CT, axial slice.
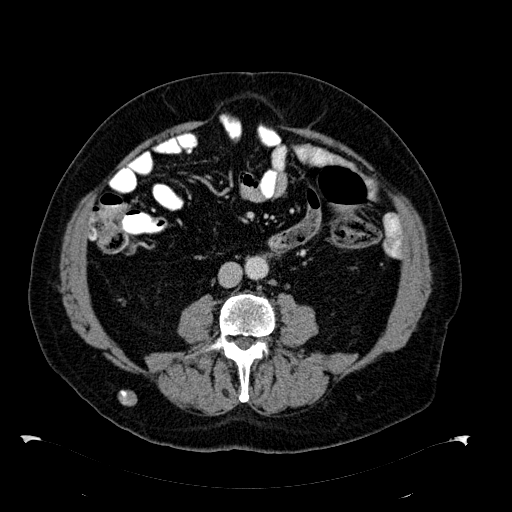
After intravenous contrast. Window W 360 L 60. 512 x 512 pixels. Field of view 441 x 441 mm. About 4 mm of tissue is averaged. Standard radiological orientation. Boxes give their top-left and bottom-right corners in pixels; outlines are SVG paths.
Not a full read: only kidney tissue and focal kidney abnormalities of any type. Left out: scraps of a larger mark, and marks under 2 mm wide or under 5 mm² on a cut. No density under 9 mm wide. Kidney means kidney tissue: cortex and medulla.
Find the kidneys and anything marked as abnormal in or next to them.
No kidney is on this slice, which lies less than 3 cm below the level of the kidneys.